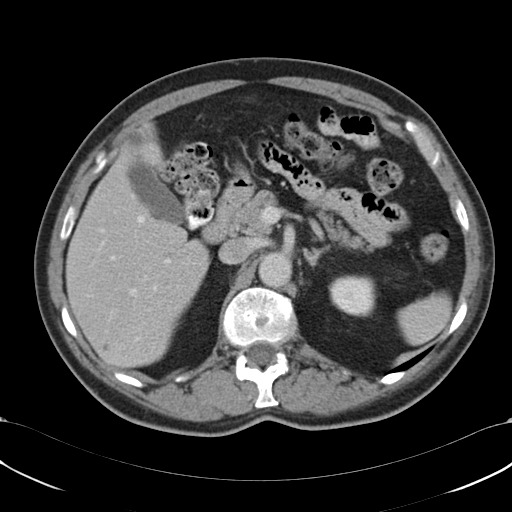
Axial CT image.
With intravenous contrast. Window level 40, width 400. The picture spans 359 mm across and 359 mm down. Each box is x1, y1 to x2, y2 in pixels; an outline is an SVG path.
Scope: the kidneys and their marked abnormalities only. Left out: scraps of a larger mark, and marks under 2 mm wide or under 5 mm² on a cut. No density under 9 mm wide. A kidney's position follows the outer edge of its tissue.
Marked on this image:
This cut lies at the very end of the right kidney. Left kidney x1=329 y1=275 x2=376 y2=317, cut through its upper third.
No focal abnormality is recorded in the left kidney on this cut.